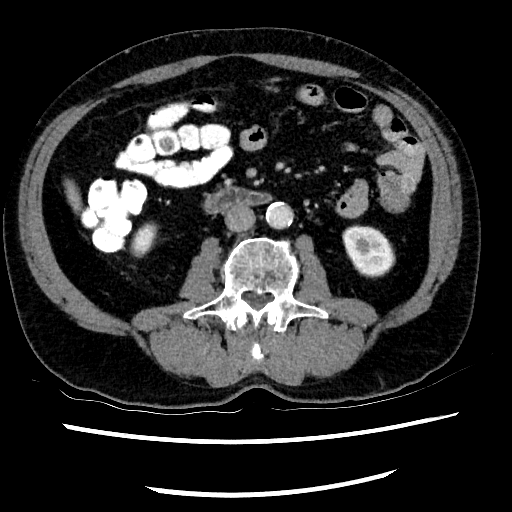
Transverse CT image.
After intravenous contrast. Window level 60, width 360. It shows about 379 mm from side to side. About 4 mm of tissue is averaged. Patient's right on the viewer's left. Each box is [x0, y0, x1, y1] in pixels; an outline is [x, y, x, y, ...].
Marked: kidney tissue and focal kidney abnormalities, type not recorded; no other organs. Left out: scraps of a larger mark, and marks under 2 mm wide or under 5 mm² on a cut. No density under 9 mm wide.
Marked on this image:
The right renal parenchyma is at [129, 220, 160, 259]. Left kidney [341, 224, 396, 279]; the slice crosses its lower pole.
Focal abnormality of the left kidney, 7 by 5 mm, at [357, 238, 368, 247].
The right kidney shows no marked focal abnormality here.